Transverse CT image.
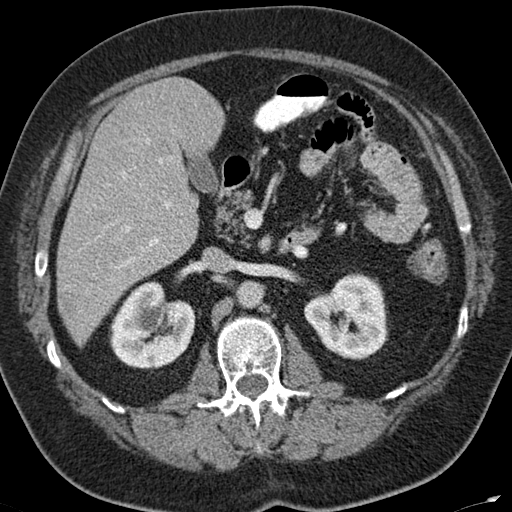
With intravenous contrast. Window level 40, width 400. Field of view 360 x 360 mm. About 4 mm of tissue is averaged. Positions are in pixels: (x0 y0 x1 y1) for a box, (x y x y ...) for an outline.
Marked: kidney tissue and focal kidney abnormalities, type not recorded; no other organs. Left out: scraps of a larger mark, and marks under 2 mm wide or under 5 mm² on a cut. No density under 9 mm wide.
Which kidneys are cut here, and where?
Right kidney tissue: (109 281 197 370). The left renal parenchyma is at (302 272 389 360).
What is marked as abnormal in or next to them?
Focal lesion of the right kidney, posterior part, 7 x 5 mm, at (146 354 155 366).
The left kidney shows no marked focal lesion here.